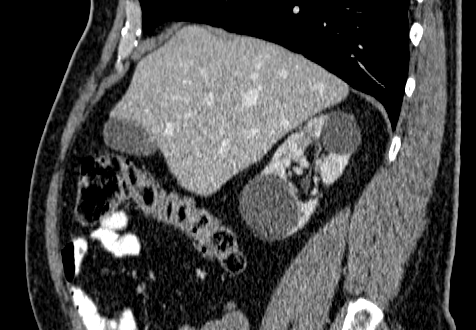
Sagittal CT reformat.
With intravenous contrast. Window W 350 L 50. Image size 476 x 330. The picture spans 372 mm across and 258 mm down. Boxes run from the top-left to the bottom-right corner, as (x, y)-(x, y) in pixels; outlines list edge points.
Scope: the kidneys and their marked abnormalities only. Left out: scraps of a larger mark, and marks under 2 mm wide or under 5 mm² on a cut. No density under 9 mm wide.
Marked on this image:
Right kidney tissue: in three parts, outline (321, 115) (328, 115) (323, 123) (322, 133) (320, 135) (322, 138) (325, 138) (325, 141) (324, 143) (314, 142) (296, 161) (294, 161) (289, 166) (287, 169) (287, 178) (292, 186) (284, 179) (282, 179) (274, 173) (265, 173) (260, 175) (269, 166) (268, 164) (273, 158) (275, 152) (290, 136) (303, 127) (311, 119) (320, 117), outline (294, 199) (297, 199) (299, 203) (306, 203) (312, 201) (314, 206) (310, 218) (295, 232) (293, 232) (288, 236) (285, 236) (286, 232) (294, 225) (297, 220) (297, 209) and outline (331, 151) (336, 155) (348, 155) (350, 153) (352, 153) (352, 156) (348, 161) (348, 163) (340, 177) (332, 184) (324, 184) (321, 181) (320, 177) (320, 163) (327, 153).
| Finding | Site and notes | Size | Density | Location |
|---|---|---|---|---|
| abnormality, right kidney | anterior lower pole | 54 x 47 mm | about 10 HU inside, lower than the kidney tissue beside it (about 110 HU) | outline (263, 173) (276, 173) (285, 179) (291, 186) (297, 188) (293, 196) (297, 207) (298, 220) (291, 230) (283, 238) (275, 242) (265, 242) (253, 234) (242, 219) (239, 211) (239, 198) (243, 188) (248, 182) |
| abnormality, right kidney | posterior upper pole | 36 x 32 mm | about 10 HU inside, close to water in density | (319, 110)-(363, 157) |